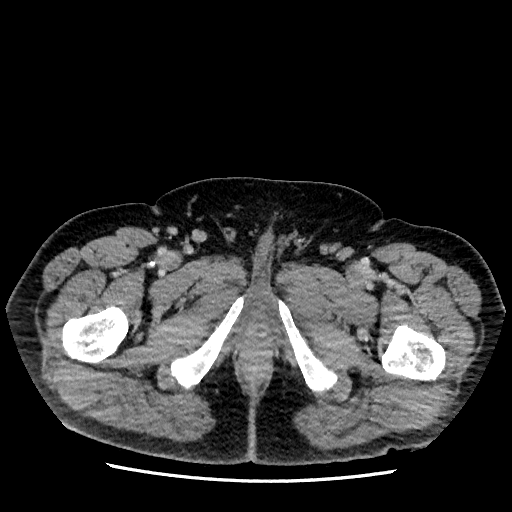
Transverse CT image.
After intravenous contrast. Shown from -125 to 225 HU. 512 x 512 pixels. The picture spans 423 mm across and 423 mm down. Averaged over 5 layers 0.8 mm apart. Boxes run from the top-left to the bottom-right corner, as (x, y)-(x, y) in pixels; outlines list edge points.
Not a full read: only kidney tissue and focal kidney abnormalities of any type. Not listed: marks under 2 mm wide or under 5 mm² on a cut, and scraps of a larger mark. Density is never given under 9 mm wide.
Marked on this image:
No kidney is on this slice, which lies about 19 cm below the level of the kidneys.